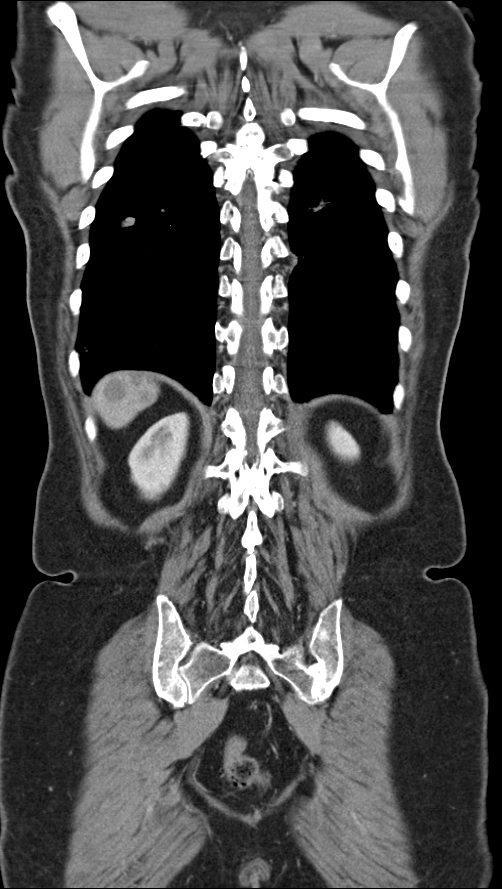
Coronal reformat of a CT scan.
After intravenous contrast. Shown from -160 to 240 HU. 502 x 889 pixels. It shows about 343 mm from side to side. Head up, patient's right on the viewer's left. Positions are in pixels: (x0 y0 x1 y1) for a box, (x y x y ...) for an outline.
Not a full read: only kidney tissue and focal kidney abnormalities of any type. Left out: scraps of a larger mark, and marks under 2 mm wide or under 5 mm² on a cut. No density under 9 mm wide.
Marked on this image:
Right kidney tissue: outline (178 413 186 414 189 423 189 438 185 446 183 457 178 466 176 474 169 486 158 495 149 495 148 493 142 491 136 486 132 480 131 471 128 464 129 456 133 447 147 429 164 417). Left kidney tissue: outline (332 423 337 423 341 426 356 441 359 450 358 458 343 458 334 449 328 438 330 433 330 425).
No focal abnormality is marked in either kidney on this image.